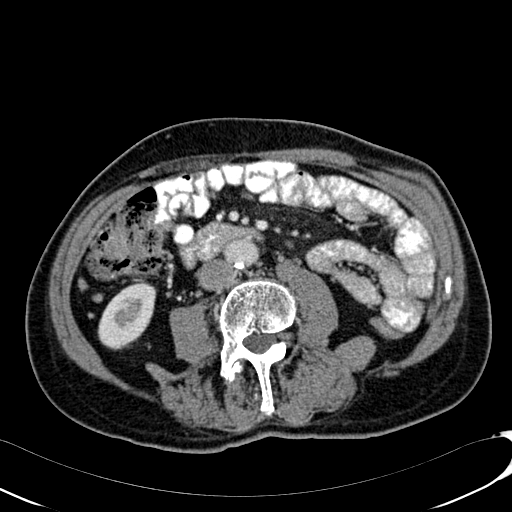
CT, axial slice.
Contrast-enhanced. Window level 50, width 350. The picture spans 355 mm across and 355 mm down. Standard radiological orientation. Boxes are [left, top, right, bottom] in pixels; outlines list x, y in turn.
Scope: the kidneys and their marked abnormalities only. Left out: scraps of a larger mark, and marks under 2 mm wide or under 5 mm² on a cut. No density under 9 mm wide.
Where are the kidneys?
The right renal parenchyma is at [99, 283, 157, 349], at the level of its lower third. This cut lies at the very end of the left kidney.
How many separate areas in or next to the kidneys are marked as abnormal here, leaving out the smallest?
None.
No lesion is recorded in the right kidney on this cut.